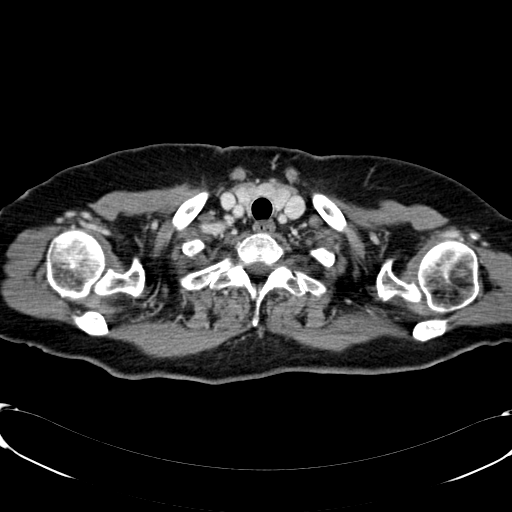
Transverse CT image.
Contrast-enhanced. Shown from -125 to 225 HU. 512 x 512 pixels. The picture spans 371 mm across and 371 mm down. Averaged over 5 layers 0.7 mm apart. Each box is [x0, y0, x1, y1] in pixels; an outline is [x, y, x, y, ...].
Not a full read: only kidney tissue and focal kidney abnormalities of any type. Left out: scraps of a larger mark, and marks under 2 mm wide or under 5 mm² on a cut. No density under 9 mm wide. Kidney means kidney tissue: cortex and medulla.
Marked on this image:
This slice is about 24 cm above the level of the kidneys and shows no kidney.